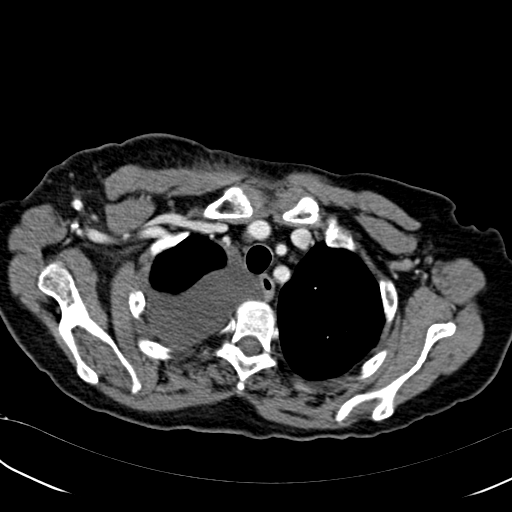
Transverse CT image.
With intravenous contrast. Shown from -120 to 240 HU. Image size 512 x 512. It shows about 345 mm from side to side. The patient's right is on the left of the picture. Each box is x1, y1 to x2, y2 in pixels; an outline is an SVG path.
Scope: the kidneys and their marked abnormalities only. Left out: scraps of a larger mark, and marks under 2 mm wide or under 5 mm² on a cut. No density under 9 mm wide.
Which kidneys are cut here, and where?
This slice is roughly 22 cm above the level of the kidney and shows no kidney.
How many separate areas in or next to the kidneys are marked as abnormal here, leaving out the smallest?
None.